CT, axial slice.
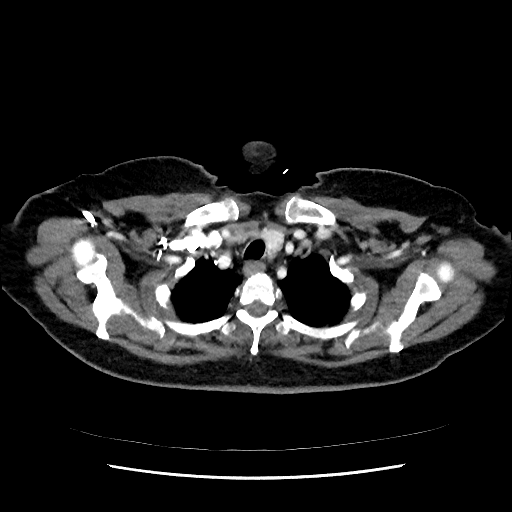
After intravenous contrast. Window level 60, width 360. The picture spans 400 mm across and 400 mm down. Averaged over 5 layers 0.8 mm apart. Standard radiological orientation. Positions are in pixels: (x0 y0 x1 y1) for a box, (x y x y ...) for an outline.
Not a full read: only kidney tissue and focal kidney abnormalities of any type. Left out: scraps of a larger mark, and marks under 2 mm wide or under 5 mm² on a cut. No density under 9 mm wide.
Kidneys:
The slice lies above the level of the kidneys, by roughly 20 cm; no kidney tissue is cut.